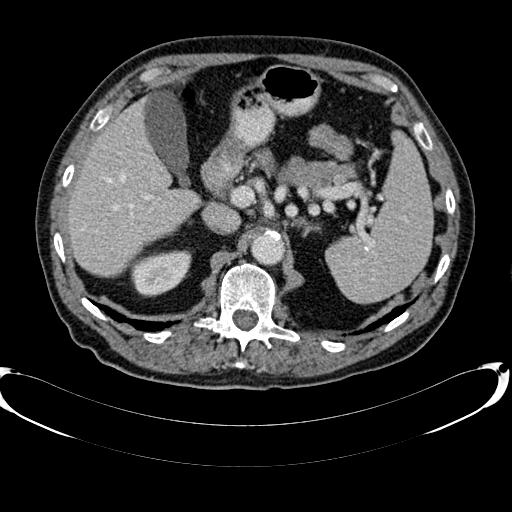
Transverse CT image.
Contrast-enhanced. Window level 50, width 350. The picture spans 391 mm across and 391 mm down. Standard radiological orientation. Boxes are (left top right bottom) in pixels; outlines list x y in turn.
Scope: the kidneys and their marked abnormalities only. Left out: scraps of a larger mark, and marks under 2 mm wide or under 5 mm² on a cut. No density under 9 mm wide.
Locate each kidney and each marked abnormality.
The right renal parenchyma is at (130 249 193 298); the slice crosses its upper pole. No left kidney on this image.
No lesion is recorded in the right kidney on this cut.